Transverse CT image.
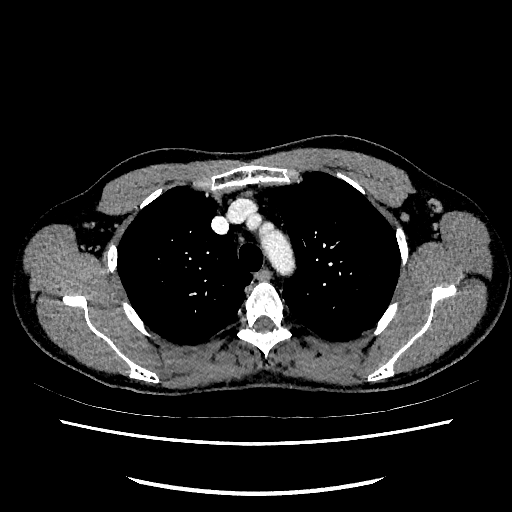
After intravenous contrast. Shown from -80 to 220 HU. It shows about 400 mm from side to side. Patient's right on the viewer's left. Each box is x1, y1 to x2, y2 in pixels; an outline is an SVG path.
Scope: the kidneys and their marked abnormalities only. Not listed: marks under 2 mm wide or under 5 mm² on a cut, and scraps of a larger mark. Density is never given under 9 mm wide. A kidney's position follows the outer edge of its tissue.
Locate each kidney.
This slice is about 22 cm above the level of the kidneys and shows no kidney.
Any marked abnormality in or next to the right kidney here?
No.
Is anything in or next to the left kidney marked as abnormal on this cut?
No.